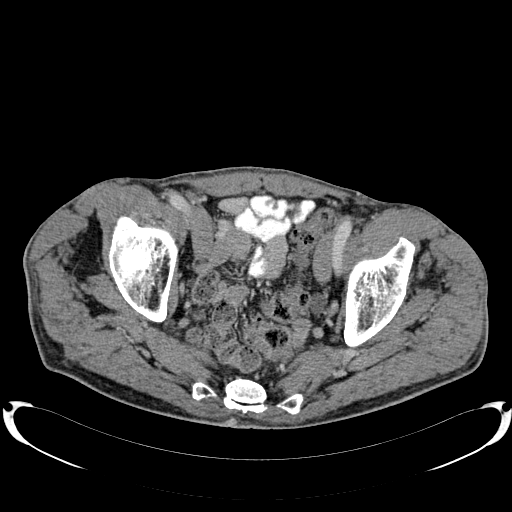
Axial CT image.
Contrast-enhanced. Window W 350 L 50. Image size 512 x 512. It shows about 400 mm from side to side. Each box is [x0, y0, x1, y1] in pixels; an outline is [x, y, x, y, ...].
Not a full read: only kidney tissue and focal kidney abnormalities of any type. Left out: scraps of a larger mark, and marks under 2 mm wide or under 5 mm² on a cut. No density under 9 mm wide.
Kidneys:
The slice lies below the level of the kidneys, by about 11 cm; no kidney tissue is cut.